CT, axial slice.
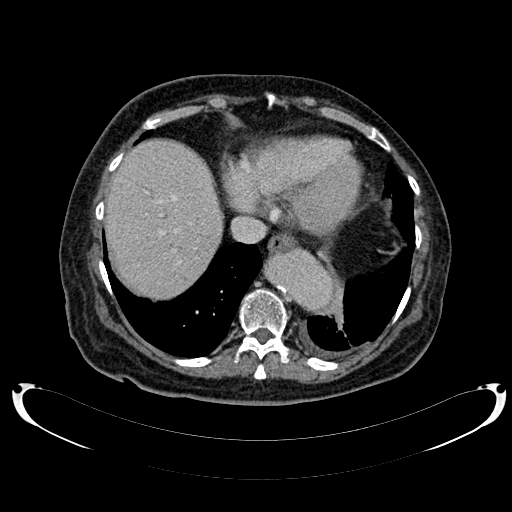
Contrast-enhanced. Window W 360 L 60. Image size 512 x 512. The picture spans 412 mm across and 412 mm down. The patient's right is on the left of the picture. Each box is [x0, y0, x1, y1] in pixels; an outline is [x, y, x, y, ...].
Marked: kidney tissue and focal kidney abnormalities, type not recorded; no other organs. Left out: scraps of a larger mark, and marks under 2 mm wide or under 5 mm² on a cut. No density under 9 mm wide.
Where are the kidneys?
No kidney is on this slice, which lies roughly 6 cm above the level of the kidneys.
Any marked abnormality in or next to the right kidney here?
No.
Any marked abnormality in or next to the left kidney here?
No.